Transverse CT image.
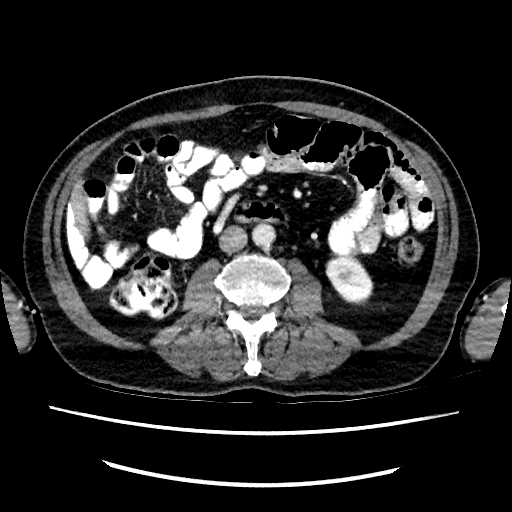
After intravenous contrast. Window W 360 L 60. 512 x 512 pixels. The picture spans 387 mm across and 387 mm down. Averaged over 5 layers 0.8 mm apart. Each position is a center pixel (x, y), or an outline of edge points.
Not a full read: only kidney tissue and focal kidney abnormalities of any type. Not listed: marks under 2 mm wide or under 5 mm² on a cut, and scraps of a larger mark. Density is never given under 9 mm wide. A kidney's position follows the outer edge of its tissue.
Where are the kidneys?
The right kidney is not seen on this cut. Left kidney tissue: outline (336, 257) (351, 257) (357, 259) (363, 265) (366, 272) (368, 273) (370, 279) (372, 280) (372, 291) (370, 292) (368, 298) (363, 302) (351, 302) (350, 300) (345, 299) (333, 287) (327, 275) (327, 262) (329, 259); the slice crosses its lower third.
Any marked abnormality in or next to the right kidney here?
No.
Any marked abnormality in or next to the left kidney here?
No. The left kidney shows no marked lesion here.